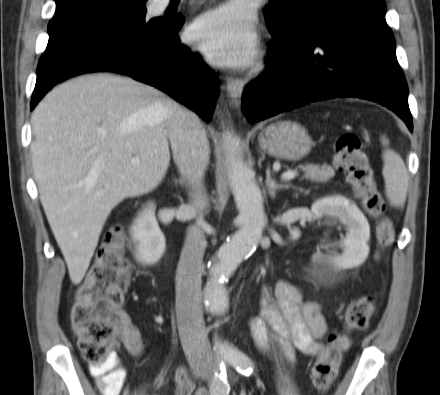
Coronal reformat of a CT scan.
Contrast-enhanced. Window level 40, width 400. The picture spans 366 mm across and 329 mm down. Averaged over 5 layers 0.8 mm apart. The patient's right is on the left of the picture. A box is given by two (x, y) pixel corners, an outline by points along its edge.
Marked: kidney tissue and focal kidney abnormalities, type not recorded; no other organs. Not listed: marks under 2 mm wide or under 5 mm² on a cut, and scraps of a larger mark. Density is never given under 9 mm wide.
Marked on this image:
Right kidney tissue: (128, 204)-(168, 267). Left kidney tissue: outline (329, 196) (345, 197) (349, 199) (349, 202) (351, 204) (357, 205) (359, 210) (368, 222) (370, 229) (368, 243) (369, 251) (366, 258) (360, 265) (348, 271) (340, 270) (339, 267) (336, 265) (334, 258) (337, 255) (346, 253) (344, 244) (348, 238) (349, 234) (337, 216) (318, 217) (313, 213) (312, 210) (314, 202) (321, 198).
The left kidney has a focal abnormality of 40 x 29 mm, medial part, outline (331, 242) (336, 242) (341, 247) (335, 258) (335, 260) (339, 265) (343, 275) (341, 282) (334, 287) (319, 287) (317, 285) (314, 285) (308, 279) (305, 279) (309, 272) (310, 265) (313, 259) (321, 253) (325, 252) (329, 246) (328, 243); attenuation near 15 HU, lower than the kidney tissue beside it (about 110 HU).
Left renal focal abnormality, at (348, 199)-(355, 206); smaller than 5 mm in this plane.
No focal abnormality is marked in the right kidney on this image.